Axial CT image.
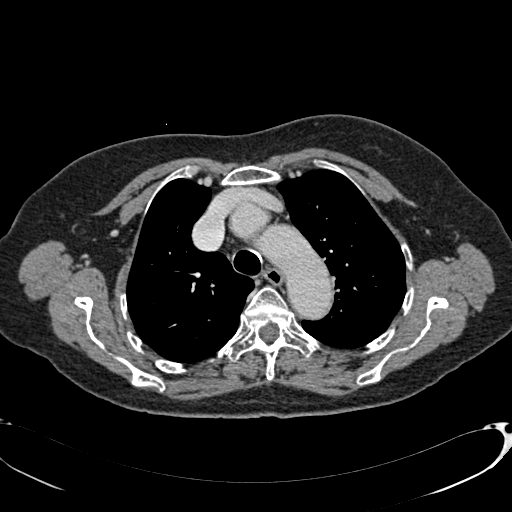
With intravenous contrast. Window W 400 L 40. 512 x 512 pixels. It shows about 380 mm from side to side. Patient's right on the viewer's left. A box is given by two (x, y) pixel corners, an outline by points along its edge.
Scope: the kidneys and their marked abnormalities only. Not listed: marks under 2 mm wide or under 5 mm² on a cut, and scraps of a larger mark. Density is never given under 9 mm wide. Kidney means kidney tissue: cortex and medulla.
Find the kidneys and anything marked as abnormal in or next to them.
The slice lies above the level of the kidneys, by roughly 20 cm; no kidney tissue is cut.